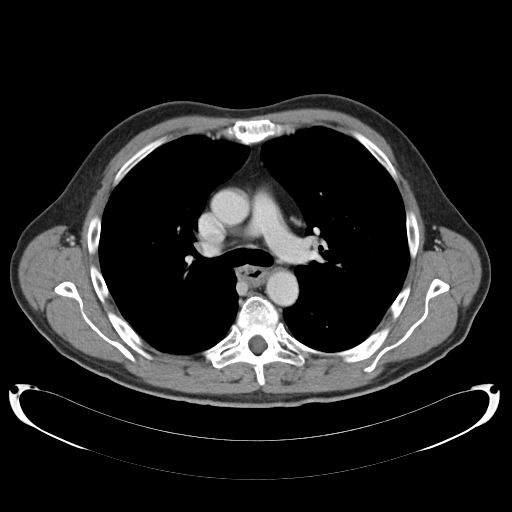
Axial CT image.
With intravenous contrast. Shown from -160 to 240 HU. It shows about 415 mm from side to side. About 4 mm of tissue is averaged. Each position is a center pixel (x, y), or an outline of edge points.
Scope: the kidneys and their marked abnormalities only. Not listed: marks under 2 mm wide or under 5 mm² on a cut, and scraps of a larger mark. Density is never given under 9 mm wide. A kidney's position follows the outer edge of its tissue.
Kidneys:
This slice is roughly 16 cm above the level of the kidneys and shows no kidney.